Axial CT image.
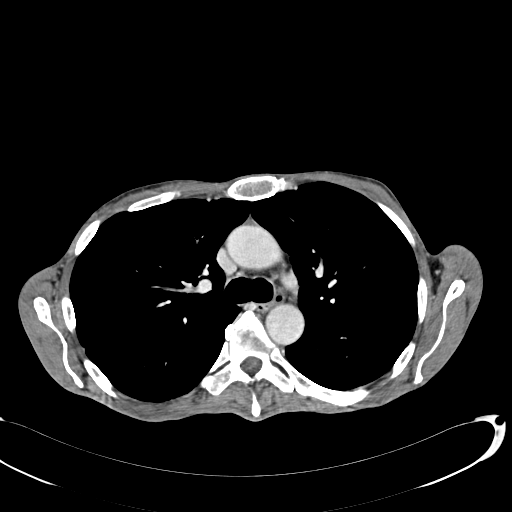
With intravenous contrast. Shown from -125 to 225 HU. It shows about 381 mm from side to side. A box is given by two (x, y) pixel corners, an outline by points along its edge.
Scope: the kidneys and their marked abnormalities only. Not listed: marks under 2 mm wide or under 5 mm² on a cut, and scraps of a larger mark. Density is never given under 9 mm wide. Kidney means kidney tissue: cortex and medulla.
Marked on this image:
No kidney is on this slice, which lies roughly 23 cm above the level of the kidney.